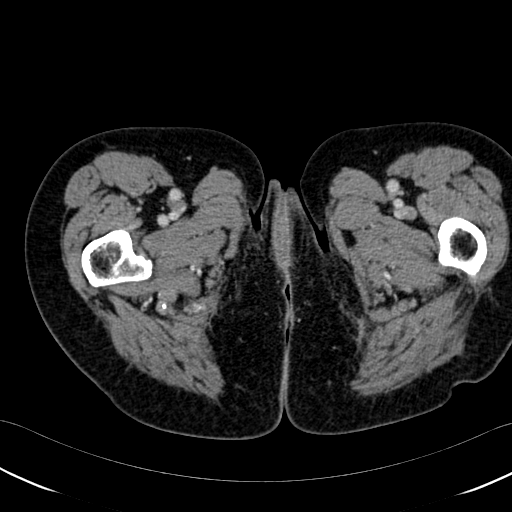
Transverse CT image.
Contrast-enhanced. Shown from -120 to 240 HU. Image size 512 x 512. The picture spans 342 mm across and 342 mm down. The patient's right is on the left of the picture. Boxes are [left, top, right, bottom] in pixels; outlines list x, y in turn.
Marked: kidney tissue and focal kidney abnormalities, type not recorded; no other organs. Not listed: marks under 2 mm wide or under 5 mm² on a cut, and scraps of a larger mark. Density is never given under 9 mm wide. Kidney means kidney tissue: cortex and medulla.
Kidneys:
No kidney is on this slice, which lies roughly 21 cm below the level of the kidneys.